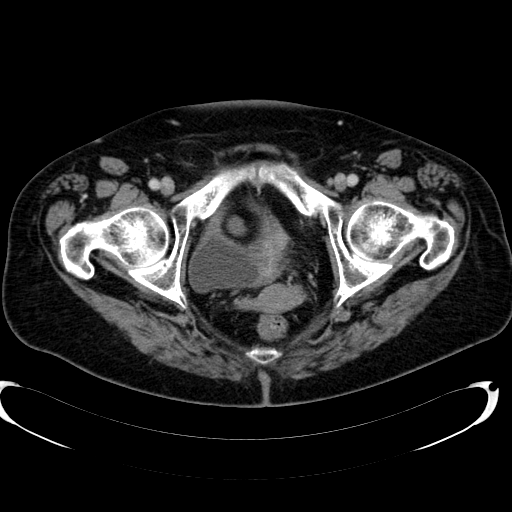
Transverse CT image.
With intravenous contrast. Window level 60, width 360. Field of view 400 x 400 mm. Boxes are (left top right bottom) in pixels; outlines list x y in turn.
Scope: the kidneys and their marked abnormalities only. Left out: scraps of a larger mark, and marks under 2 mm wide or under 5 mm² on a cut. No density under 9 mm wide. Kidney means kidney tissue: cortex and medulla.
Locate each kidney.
No kidney is on this slice, which lies about 14 cm below the level of the kidneys.
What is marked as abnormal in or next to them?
None.